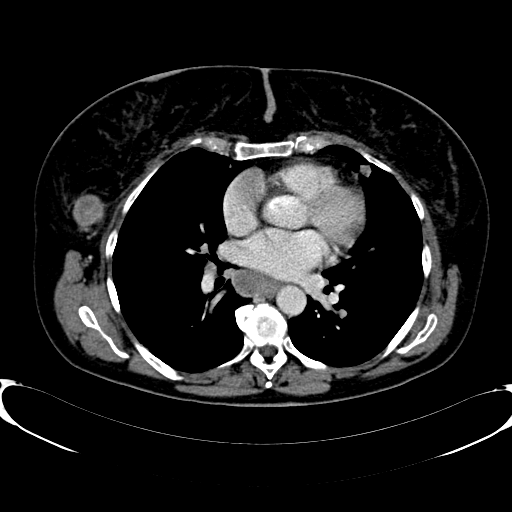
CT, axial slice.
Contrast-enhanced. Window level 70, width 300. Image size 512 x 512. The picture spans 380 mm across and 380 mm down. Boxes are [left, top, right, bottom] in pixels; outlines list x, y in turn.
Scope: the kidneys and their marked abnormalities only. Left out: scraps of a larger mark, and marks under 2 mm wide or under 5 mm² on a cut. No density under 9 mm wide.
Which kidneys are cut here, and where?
No kidney is on this slice, which lies roughly 9 cm above the level of the kidneys.
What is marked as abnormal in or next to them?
None.